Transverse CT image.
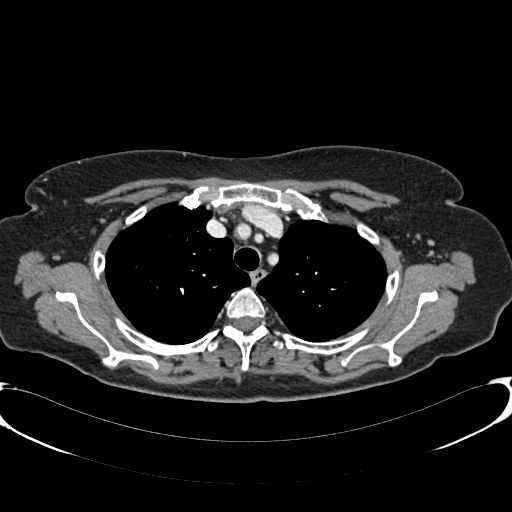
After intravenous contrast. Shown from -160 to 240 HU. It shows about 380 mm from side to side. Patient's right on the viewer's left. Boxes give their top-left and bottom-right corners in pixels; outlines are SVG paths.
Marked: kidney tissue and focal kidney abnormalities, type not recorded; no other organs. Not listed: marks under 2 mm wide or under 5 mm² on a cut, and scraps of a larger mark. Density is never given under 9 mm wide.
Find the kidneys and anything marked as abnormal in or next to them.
This slice is about 22 cm above the level of the kidney and shows no kidney.